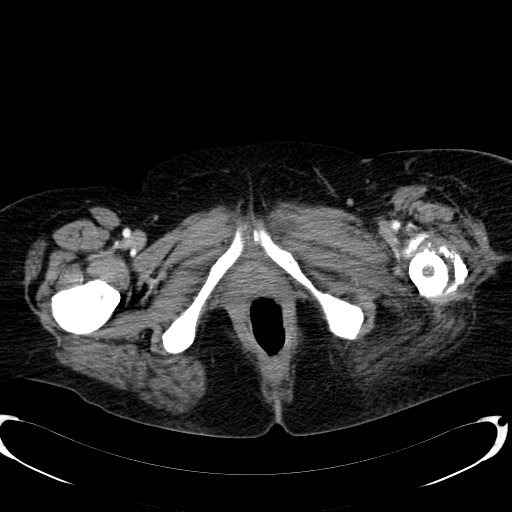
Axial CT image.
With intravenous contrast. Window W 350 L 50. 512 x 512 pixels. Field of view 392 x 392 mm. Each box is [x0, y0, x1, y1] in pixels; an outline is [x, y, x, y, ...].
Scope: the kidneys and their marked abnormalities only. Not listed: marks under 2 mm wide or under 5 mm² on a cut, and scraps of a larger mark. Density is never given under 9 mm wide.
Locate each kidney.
This slice is roughly 24 cm below the level of the kidneys and shows no kidney.
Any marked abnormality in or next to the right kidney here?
No.
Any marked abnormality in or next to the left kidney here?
No.